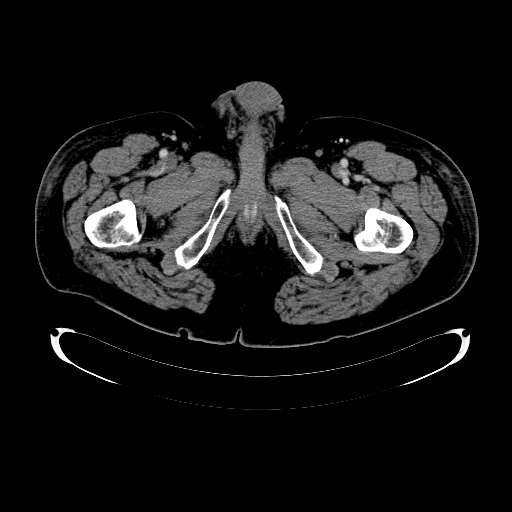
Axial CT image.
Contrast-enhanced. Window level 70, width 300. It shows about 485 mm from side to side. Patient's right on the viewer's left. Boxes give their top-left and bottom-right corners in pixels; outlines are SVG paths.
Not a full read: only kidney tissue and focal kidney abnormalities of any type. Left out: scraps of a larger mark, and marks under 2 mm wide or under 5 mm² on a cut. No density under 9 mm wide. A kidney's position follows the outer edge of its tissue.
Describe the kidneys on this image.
This slice is about 22 cm below the level of the kidneys and shows no kidney.